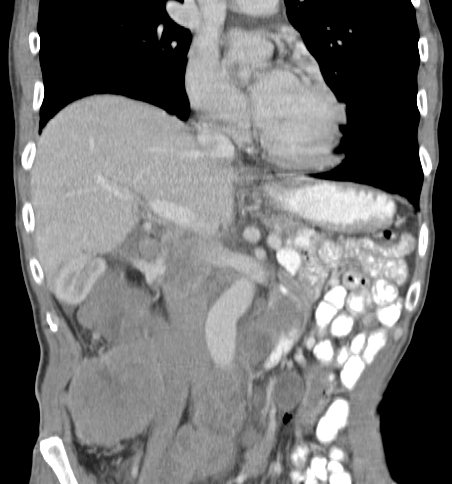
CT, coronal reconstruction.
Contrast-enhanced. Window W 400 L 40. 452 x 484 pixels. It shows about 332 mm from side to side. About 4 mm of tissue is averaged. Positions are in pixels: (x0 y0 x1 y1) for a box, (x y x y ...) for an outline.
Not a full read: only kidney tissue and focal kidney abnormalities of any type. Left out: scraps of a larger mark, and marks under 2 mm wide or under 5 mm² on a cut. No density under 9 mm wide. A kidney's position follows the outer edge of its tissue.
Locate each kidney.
Right kidney tissue: (50 250 109 312). The left kidney is not seen on this cut.
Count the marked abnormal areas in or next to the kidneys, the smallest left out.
None.
No focal abnormality is marked in the right kidney on this image.